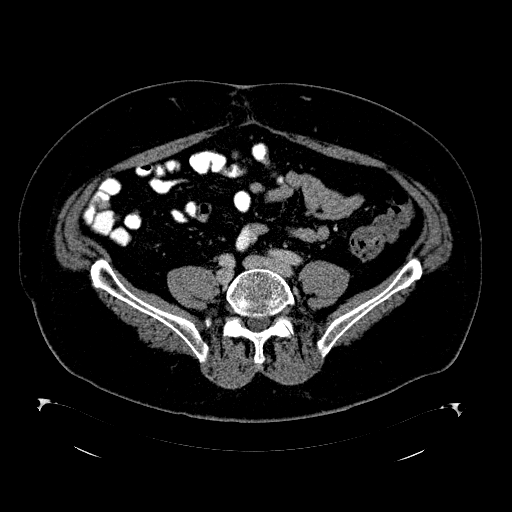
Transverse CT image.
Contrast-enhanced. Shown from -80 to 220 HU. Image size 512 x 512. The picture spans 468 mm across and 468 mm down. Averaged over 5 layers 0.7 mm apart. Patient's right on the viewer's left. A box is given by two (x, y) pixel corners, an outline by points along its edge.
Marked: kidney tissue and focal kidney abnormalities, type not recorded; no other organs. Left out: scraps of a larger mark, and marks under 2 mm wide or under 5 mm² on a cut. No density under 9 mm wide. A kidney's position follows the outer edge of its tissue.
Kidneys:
No kidney is on this slice, which lies about 7 cm below the level of the kidneys.